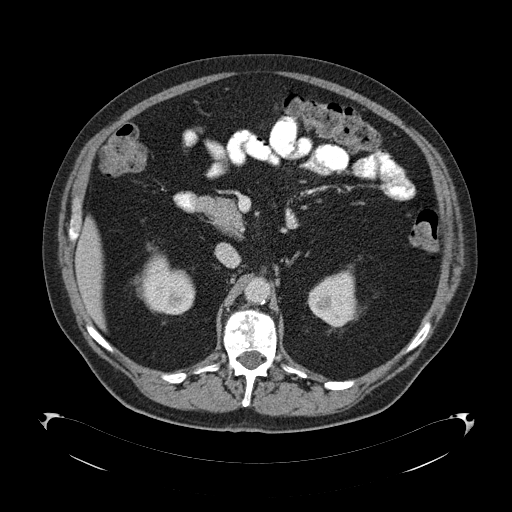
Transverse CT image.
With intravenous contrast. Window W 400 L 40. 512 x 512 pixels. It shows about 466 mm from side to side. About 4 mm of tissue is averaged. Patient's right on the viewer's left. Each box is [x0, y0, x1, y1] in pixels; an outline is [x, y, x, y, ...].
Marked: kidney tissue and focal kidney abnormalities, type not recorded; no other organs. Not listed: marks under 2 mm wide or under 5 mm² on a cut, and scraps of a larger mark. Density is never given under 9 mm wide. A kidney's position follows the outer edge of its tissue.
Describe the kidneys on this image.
Right kidney [141, 253, 196, 317]. Left kidney [307, 268, 358, 329].
No focal abnormality is recorded in either kidney on this cut.